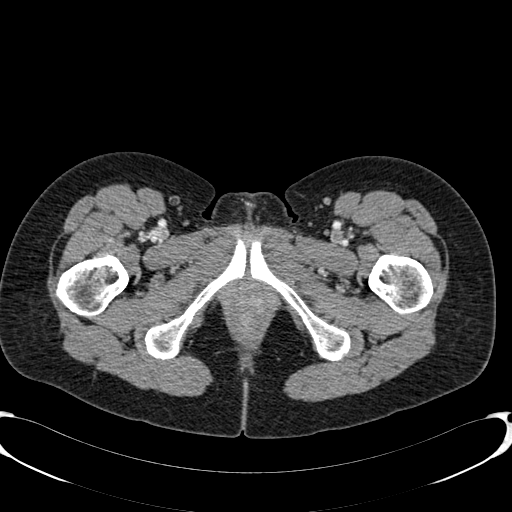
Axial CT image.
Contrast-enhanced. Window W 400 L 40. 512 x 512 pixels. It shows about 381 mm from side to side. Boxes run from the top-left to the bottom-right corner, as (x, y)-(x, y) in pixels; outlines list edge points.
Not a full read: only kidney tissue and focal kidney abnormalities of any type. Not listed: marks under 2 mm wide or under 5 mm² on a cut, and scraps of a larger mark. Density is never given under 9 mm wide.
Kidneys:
The slice lies below the level of the kidneys, by roughly 23 cm; no kidney tissue is cut.